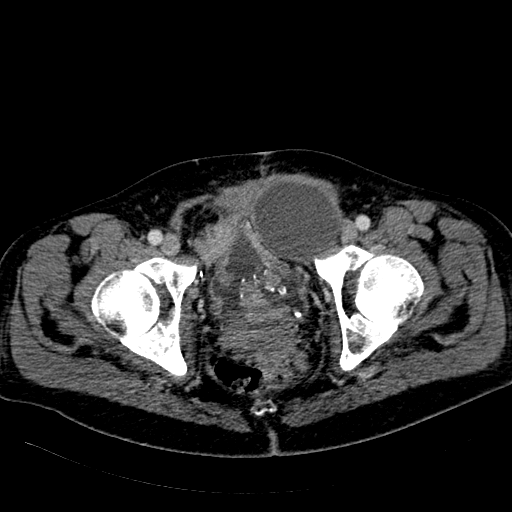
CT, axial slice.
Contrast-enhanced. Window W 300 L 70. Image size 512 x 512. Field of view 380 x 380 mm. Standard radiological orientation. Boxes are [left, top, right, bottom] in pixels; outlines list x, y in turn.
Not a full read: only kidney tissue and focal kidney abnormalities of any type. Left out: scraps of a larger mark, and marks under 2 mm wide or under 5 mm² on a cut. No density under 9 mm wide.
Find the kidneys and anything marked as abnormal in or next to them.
No kidney is on this slice, which lies about 16 cm below the level of the kidneys.